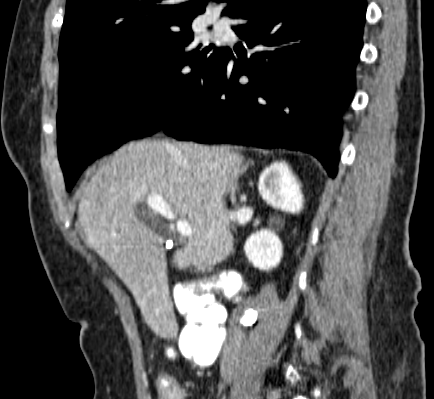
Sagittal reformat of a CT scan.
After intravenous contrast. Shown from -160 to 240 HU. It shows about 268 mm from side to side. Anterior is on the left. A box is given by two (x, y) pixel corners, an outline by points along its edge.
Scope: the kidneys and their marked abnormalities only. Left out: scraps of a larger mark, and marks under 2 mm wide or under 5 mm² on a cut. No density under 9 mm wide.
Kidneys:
Right kidney tissue: in two parts, outline (259, 231) (271, 231) (277, 236) (282, 246) (279, 262) (276, 267) (270, 270) (260, 270) (257, 267) (255, 267) (249, 261) (244, 249) (245, 244) (250, 239) (250, 237) and outline (275, 163) (281, 163) (288, 168) (293, 176) (300, 183) (301, 190) (303, 193) (303, 208) (301, 211) (291, 214) (287, 211) (284, 211) (280, 207) (274, 207) (268, 202) (265, 202) (261, 196) (259, 191) (259, 181) (261, 176) (266, 168) (270, 168).
The right kidney shows no marked abnormality here.